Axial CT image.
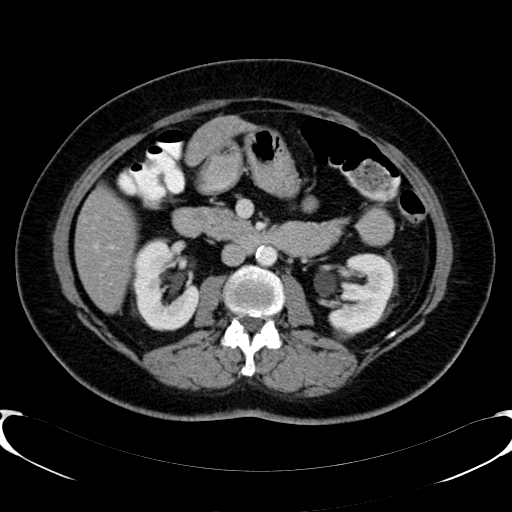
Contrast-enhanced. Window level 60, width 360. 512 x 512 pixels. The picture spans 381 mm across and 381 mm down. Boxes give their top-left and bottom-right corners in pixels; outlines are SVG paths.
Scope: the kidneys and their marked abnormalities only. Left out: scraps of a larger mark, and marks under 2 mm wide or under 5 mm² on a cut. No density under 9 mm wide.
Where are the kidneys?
Right kidney tissue: x1=132 y1=239 x2=201 y2=331. Left kidney tissue: outline M361 254H374L384 258L388 262L392 268L393 287L380 319L370 328L354 336H349V334L345 331L341 329H335L333 325L328 321V316L337 309L352 305L357 302L347 301L342 297V294L343 287L346 284L361 286L364 284L366 281L362 275L351 270L347 266L349 259Z, cut through its middle third.
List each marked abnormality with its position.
Abnormality of the left kidney, posteromedial part, 13 x 9 mm, at x1=331 y1=328 x2=350 y2=342.
The right kidney shows no marked abnormality here.